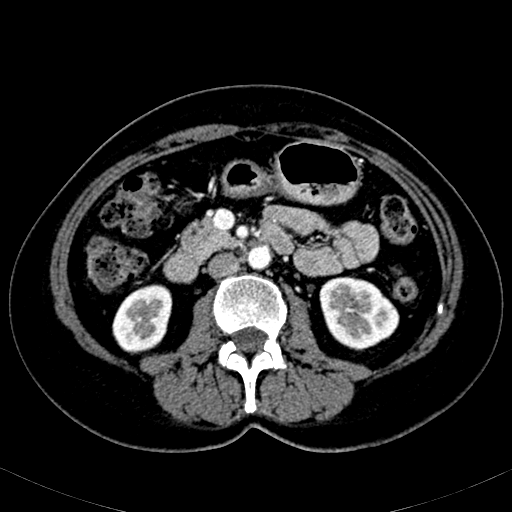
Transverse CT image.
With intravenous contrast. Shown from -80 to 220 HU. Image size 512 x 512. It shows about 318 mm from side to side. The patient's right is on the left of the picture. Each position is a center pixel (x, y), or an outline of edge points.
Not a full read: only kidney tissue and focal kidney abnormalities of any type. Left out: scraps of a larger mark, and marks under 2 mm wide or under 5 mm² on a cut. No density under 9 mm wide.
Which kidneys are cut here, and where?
Right kidney tissue: outline (151, 285) (166, 287) (170, 291) (172, 297) (172, 305) (168, 325) (164, 336) (157, 345) (149, 349) (142, 351) (125, 350) (119, 345) (114, 335) (113, 324) (116, 312) (129, 294) (138, 289), at the level of its lower pole. Left kidney tissue: outline (337, 277) (353, 277) (368, 281) (378, 287) (383, 295) (392, 302) (399, 312) (399, 323) (390, 338) (385, 339) (371, 347) (353, 348) (341, 343) (333, 336) (323, 315) (323, 309) (320, 303) (320, 290) (321, 287) (323, 287) (329, 280), at the level of its lower pole.
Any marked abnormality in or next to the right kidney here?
No. No focal lesion is recorded in the right kidney on this cut.
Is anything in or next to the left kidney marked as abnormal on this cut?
No. The left kidney shows no marked focal lesion here.